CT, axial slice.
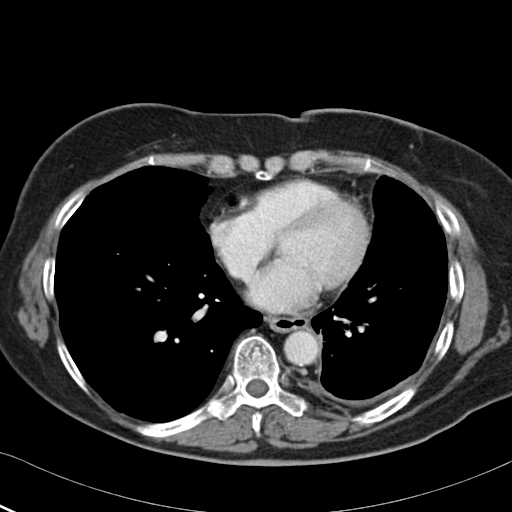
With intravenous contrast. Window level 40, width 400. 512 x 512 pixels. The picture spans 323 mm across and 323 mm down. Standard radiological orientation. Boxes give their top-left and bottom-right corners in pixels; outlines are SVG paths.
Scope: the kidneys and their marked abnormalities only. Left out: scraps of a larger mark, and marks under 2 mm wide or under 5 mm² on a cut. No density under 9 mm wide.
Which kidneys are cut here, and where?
No kidney is on this slice, which lies about 10 cm above the level of the kidneys.
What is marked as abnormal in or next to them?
None.